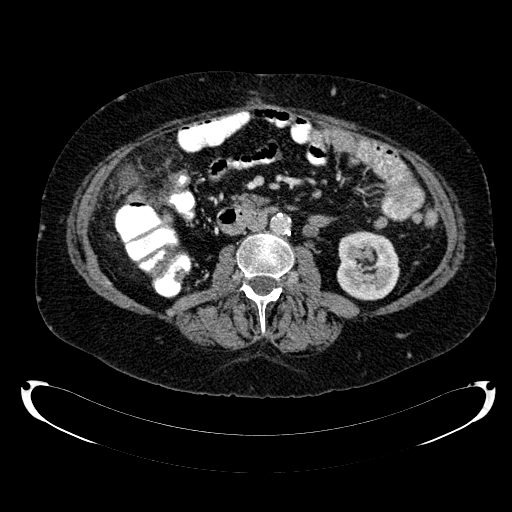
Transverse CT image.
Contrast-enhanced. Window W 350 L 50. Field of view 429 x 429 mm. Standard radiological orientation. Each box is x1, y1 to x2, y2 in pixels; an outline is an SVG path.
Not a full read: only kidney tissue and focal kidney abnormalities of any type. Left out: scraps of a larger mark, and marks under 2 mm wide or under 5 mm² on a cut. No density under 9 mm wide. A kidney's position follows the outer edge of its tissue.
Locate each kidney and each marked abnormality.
The right kidney is not seen on this cut. The left renal parenchyma is at x1=336 y1=230 x2=402 y2=302; the slice crosses its lower pole.
No lesion is recorded in the left kidney on this cut.